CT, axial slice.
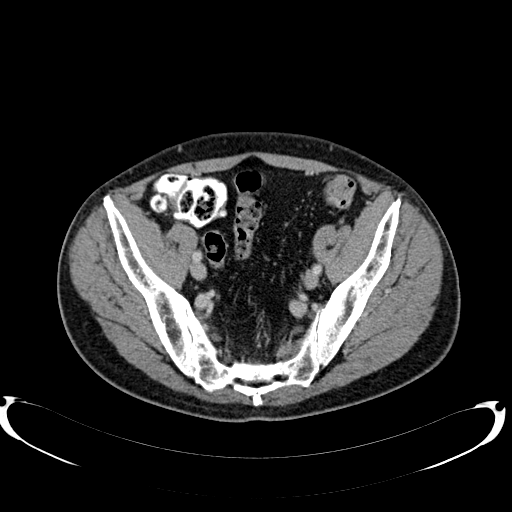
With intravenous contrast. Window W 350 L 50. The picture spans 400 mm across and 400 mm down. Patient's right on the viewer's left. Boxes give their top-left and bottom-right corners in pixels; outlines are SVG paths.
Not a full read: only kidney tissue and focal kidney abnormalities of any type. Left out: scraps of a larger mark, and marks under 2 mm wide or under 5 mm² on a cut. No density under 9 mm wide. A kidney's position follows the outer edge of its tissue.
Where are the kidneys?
No kidney is on this slice, which lies roughly 11 cm below the level of the kidneys.
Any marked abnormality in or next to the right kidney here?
No.
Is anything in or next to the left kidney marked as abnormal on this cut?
No.